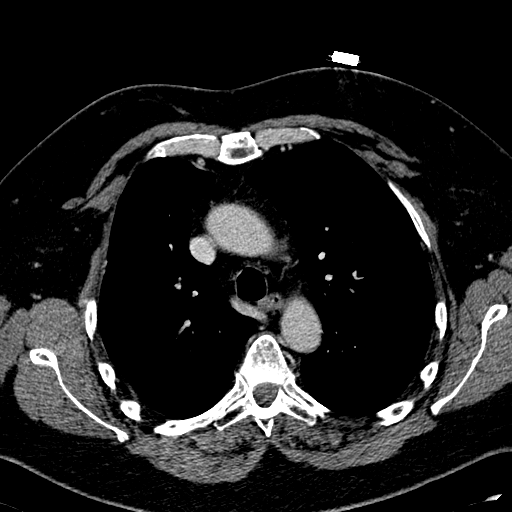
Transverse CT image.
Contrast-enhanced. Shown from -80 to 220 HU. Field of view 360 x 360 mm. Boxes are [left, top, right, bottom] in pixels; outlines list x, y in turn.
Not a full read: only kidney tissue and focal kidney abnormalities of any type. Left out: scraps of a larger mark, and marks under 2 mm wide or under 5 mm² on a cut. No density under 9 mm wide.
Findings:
This slice is about 18 cm above the level of the kidneys and shows no kidney.